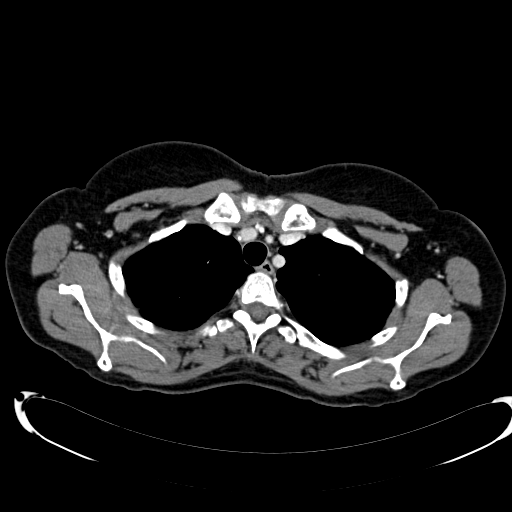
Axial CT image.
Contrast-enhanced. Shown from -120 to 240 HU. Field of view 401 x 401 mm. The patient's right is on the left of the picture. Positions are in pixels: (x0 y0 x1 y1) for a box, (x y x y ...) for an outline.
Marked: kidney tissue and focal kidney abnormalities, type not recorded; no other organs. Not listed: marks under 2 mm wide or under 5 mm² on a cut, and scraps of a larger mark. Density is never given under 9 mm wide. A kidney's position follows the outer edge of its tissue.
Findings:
No kidney is on this slice, which lies roughly 24 cm above the level of the kidneys.